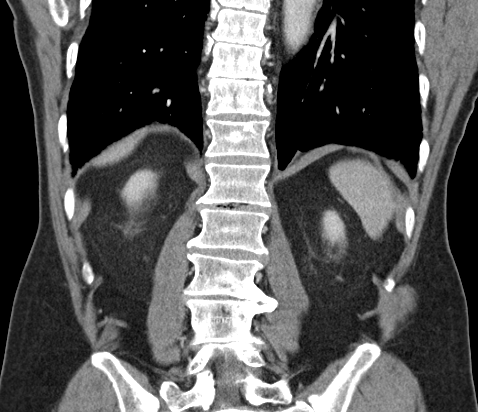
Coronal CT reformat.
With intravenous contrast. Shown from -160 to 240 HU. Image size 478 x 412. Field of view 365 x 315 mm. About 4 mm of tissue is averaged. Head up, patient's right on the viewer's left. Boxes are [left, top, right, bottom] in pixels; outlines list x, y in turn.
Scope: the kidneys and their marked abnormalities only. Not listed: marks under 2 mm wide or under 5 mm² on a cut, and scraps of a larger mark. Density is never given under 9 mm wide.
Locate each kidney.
Right kidney tissue: [122, 170, 156, 207]. Left kidney [321, 209, 348, 247].
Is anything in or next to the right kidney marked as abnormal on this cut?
No. The right kidney shows no marked abnormality here.
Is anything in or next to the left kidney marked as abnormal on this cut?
No. The left kidney shows no marked abnormality here.